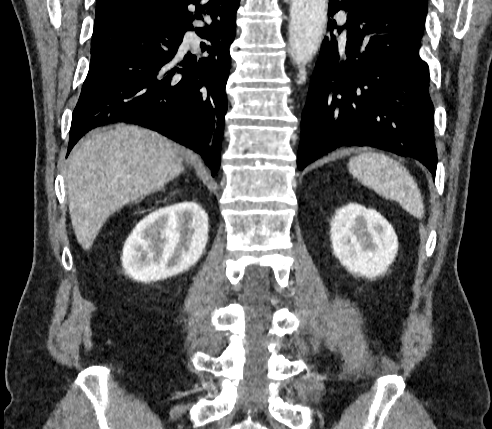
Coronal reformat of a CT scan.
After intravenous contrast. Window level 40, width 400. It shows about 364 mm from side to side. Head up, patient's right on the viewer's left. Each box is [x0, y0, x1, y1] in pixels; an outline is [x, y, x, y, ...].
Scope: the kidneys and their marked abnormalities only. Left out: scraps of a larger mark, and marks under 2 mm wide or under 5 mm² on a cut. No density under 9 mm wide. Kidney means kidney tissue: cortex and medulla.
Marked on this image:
Right kidney [121, 199, 210, 284]. Left kidney tissue: [329, 202, 399, 279].
No focal lesion is recorded in either kidney on this cut.